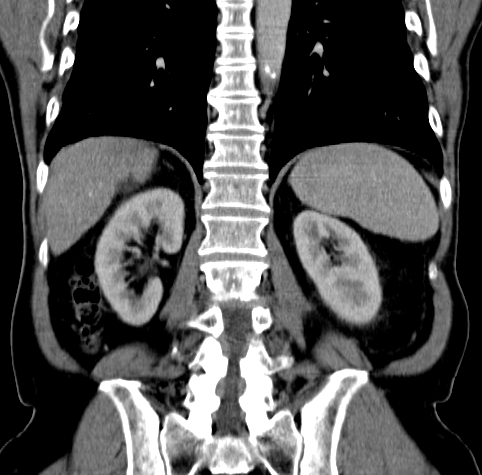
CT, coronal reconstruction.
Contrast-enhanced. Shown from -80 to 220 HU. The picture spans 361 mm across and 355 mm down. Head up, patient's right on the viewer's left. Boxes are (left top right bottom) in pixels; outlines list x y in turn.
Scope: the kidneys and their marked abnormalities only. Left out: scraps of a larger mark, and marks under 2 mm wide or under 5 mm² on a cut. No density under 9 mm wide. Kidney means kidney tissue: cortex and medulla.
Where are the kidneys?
Right kidney tissue: outline (157 187 171 189 182 199 184 207 183 242 181 248 175 253 166 253 161 249 155 249 154 247 156 245 157 235 160 234 162 232 159 230 160 226 155 222 141 236 143 242 136 243 132 240 126 244 131 247 136 247 139 250 126 251 123 256 122 262 124 277 127 281 131 293 135 297 138 297 142 293 148 281 152 278 161 279 163 286 162 297 152 317 142 326 132 327 118 316 112 304 104 295 94 257 100 243 101 235 105 227 123 201 148 189). Left kidney tissue: outline (307 210 316 211 339 219 352 227 360 236 367 251 378 269 377 277 382 296 378 310 371 320 367 322 352 322 344 318 329 307 325 303 314 281 303 265 298 254 293 227 296 217 303 211).
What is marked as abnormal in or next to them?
No focal abnormality is marked in either kidney on this image.